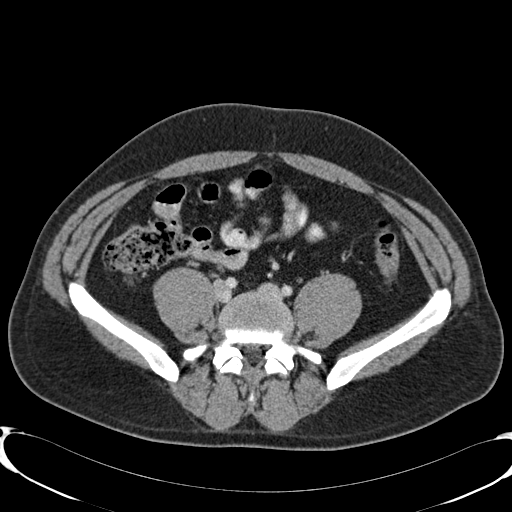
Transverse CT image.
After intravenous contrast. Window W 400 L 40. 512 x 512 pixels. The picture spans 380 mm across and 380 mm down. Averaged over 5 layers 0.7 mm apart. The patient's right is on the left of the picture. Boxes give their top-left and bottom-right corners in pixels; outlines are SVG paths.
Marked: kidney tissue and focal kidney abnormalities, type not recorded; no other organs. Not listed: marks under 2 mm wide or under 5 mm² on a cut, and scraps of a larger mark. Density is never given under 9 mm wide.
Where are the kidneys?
The slice lies below the level of the kidneys, by roughly 9 cm; no kidney tissue is cut.
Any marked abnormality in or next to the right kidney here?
No.
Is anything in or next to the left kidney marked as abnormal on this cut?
No.